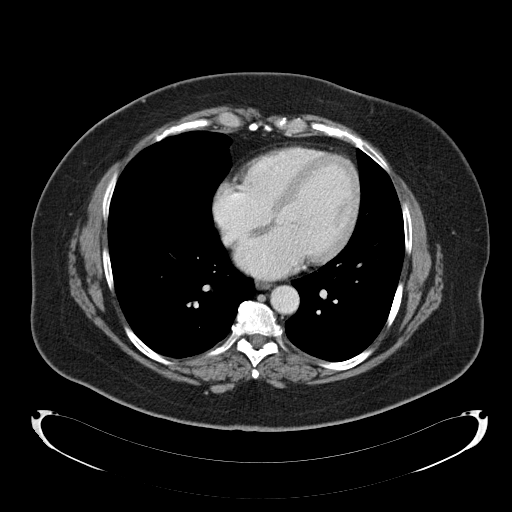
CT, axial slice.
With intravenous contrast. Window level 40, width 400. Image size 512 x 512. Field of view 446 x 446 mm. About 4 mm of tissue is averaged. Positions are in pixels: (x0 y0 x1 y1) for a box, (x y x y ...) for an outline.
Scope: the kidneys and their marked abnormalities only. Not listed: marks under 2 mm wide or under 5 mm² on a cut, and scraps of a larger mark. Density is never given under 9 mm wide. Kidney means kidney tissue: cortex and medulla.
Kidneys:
The slice lies above the level of the kidneys, by about 10 cm; no kidney tissue is cut.